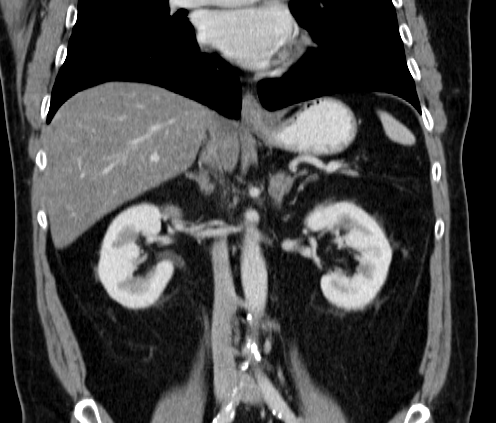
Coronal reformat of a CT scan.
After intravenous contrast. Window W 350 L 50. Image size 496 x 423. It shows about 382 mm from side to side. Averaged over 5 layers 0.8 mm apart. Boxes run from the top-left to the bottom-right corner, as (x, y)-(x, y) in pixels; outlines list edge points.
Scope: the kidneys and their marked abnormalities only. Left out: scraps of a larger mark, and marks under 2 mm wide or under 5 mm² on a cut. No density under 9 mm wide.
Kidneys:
The right renal parenchyma is at (96, 201)-(181, 311). The left renal parenchyma is at (303, 200)-(394, 310).
No focal abnormality is recorded in either kidney on this cut.